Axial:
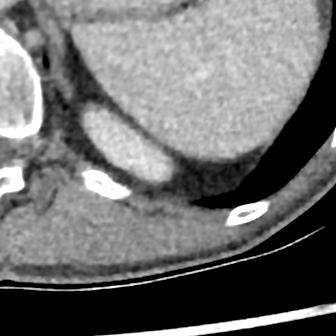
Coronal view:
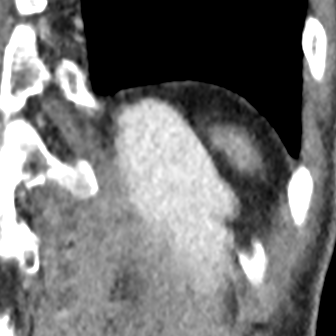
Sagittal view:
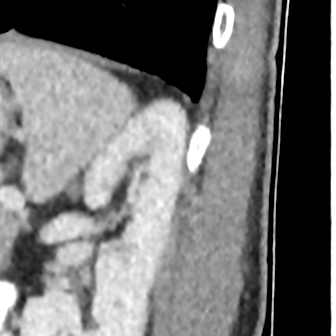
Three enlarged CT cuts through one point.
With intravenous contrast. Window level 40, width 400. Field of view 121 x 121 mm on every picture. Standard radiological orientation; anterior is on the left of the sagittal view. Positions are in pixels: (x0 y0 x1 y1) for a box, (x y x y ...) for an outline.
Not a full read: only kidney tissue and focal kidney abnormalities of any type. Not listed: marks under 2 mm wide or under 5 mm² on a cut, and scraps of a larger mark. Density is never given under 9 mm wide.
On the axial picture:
Left kidney tissue: outline (92 111 112 114 125 125 134 130 168 161 170 165 169 173 162 180 152 181 148 177 139 176 109 157 97 146 97 143 91 137 90 132 86 128 86 117); the slice crosses its upper pole.
No focal abnormality is marked in the left kidney on this image.
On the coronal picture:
Left kidney tissue: outline (146 98 161 99 180 116 196 143 207 156 220 176 222 186 228 191 237 208 237 213 224 222 224 226 231 238 231 250 227 260 225 280 222 283 202 282 200 274 191 268 189 260 182 253 175 248 166 247 159 240 156 234 148 227 146 220 139 213 129 189 121 179 119 148 123 141 123 126 127 119 127 110 130 107 138 105).
The left kidney shows no marked lesion here.
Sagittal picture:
Left kidney tissue: outline (158 98 171 98 176 102 187 115 188 129 182 146 181 170 174 198 174 215 170 222 170 231 158 260 152 288 146 298 146 313 141 335 72 335 67 330 61 331 57 335 21 335 23 310 27 302 32 300 74 301 77 303 75 311 76 317 83 326 92 334 97 333 101 330 102 322 92 311 96 294 96 281 101 266 100 259 111 253 125 250 123 243 132 227 135 197 143 180 145 159 142 156 130 156 126 161 122 178 108 192 105 198 95 205 88 205 83 200 83 194 88 190 84 176 107 151 119 134 133 124 155 99) (cut off by the picture's edge).
No lesion is recorded in the left kidney on this cut.